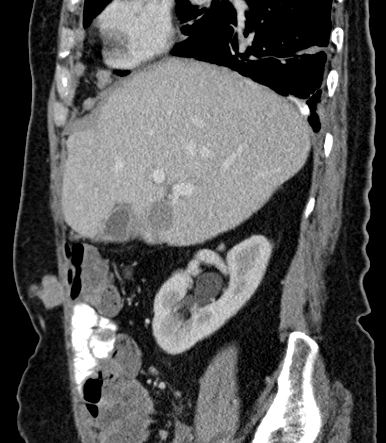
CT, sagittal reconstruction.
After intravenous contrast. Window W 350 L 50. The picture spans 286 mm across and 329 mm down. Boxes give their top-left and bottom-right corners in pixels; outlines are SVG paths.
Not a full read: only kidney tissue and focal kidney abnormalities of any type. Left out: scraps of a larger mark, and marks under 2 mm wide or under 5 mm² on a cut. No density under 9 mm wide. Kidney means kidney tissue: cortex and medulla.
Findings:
Right kidney tissue: outline M252 235L265 236L272 246V256L267 262L263 273V280L260 285L246 303L209 337L199 341L184 352L174 355L168 354L159 345L152 329L155 298L158 295L162 286L171 276L176 273H180L187 279V292L178 301L177 306L178 315L183 319H189L194 314L215 301L224 292L231 278V273L226 261L228 254L230 250L236 245Z.
The right kidney shows no marked focal lesion here.